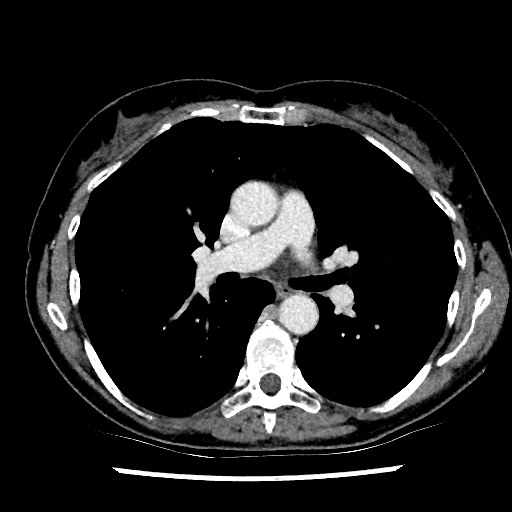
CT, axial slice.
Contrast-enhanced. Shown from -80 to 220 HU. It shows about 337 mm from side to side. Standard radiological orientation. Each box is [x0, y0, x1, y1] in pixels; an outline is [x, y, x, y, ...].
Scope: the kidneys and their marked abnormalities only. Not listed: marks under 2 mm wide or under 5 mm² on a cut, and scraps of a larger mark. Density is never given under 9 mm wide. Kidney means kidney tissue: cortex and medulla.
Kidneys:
No kidney is on this slice, which lies roughly 15 cm above the level of the kidneys.